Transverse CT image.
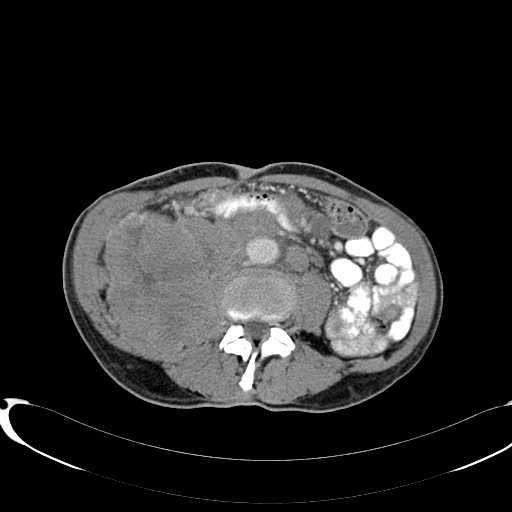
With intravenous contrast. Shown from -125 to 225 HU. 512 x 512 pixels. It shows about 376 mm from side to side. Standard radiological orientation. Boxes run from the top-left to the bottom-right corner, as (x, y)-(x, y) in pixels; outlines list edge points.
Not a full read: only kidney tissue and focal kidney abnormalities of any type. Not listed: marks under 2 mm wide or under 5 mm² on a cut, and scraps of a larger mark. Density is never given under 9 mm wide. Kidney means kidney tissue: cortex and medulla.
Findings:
This slice is less than 3 cm below the level of the kidneys and shows no kidney.